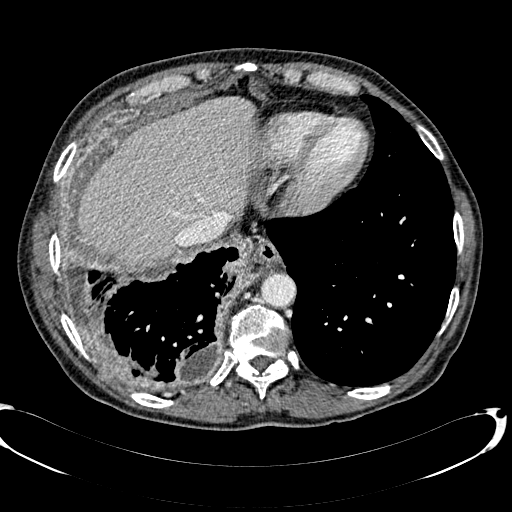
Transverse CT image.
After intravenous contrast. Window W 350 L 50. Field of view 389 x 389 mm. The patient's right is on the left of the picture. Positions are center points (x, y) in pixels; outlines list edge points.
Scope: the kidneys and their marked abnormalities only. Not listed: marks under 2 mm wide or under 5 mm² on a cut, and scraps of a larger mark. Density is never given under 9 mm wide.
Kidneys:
No kidney is on this slice, which lies roughly 5 cm above the level of the kidney.